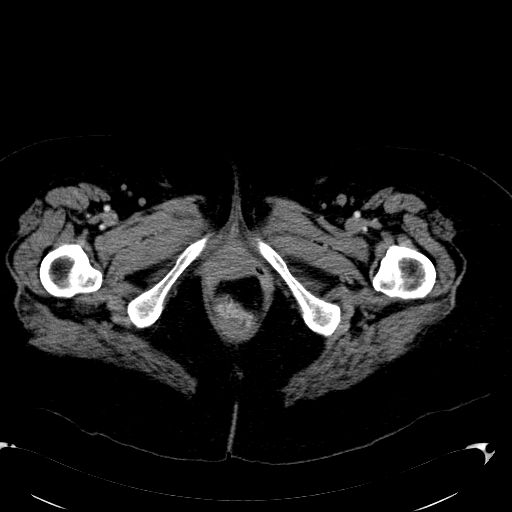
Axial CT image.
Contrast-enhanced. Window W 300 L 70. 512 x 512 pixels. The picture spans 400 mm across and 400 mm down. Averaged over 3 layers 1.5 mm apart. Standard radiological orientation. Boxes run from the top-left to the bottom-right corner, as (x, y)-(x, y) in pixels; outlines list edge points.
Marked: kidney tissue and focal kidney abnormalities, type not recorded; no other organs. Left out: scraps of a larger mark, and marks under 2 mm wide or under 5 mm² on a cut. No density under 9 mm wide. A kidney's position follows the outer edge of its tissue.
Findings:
The slice lies below the level of the kidneys, by about 23 cm; no kidney tissue is cut.